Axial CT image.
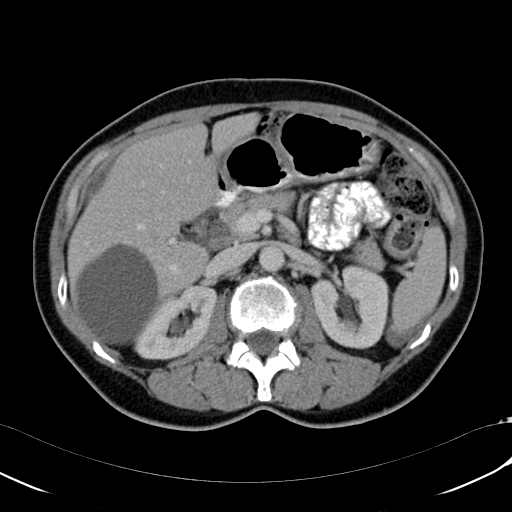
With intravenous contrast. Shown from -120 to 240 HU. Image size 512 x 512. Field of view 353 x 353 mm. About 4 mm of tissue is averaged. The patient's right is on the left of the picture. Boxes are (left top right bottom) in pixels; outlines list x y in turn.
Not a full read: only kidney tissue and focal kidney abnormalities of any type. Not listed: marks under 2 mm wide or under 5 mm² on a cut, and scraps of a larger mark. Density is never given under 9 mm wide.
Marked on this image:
The right renal parenchyma is at (134 285 219 361). Left kidney tissue: (309 265 390 350).
No focal abnormality is marked in either kidney on this image.